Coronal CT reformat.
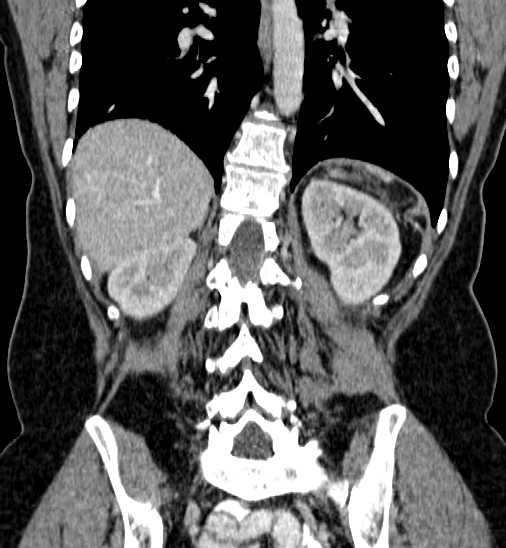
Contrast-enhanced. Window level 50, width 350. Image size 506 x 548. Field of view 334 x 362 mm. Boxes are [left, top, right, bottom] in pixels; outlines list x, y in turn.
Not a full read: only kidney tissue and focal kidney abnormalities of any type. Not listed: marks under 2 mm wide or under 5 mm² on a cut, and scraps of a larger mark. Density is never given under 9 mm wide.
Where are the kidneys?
The right renal parenchyma is at [106, 237, 199, 322]. Left kidney tissue: [300, 178, 403, 306].
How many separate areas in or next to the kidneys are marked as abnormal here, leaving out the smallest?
None.
No focal abnormality is recorded in either kidney on this cut.